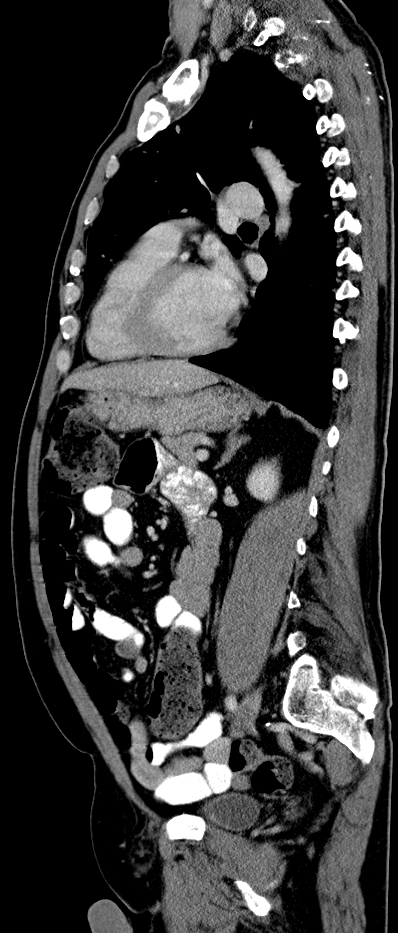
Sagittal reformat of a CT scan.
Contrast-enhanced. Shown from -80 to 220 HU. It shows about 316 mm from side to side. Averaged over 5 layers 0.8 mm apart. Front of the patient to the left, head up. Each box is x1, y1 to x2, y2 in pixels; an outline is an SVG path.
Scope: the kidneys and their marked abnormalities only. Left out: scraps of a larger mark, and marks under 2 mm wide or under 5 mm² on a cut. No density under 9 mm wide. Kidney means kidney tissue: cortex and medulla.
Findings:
Left kidney x1=244 y1=461 x2=281 y2=501.
The left kidney shows no marked lesion here.